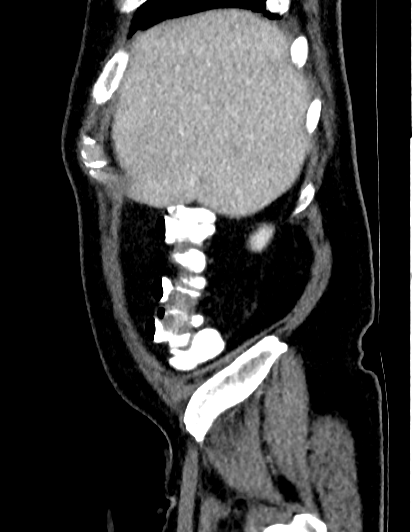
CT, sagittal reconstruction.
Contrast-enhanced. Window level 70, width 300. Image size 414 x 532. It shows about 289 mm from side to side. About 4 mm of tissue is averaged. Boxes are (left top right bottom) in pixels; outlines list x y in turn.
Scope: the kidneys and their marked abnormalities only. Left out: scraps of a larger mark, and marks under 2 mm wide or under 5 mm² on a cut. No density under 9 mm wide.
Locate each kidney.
Right kidney tissue: (248 225 274 252).
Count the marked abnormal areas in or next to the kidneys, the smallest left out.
None.
No focal abnormality is marked in the right kidney on this image.